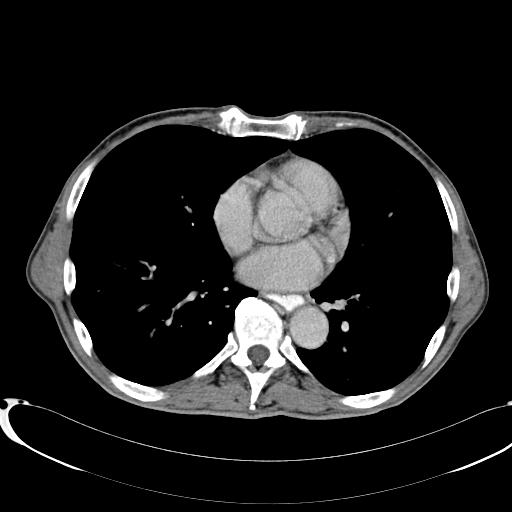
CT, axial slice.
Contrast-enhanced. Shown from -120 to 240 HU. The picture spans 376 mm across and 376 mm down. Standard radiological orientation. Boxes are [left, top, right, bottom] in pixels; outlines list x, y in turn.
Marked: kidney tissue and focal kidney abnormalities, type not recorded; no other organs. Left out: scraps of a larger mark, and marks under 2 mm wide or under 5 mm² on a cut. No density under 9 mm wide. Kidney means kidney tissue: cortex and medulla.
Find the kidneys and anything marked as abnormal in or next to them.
No kidney is on this slice, which lies about 9 cm above the level of the kidneys.